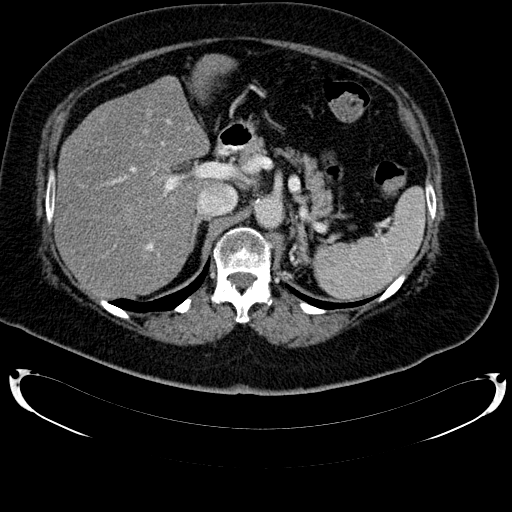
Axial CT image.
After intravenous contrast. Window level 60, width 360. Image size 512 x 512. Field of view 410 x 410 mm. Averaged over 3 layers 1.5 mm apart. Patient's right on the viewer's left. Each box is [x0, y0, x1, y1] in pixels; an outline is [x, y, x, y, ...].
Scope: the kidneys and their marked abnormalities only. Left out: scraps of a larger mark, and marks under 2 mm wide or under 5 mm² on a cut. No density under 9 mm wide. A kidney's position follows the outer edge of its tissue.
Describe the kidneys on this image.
No kidney is on this slice, which lies less than 3 cm above the level of the kidney.